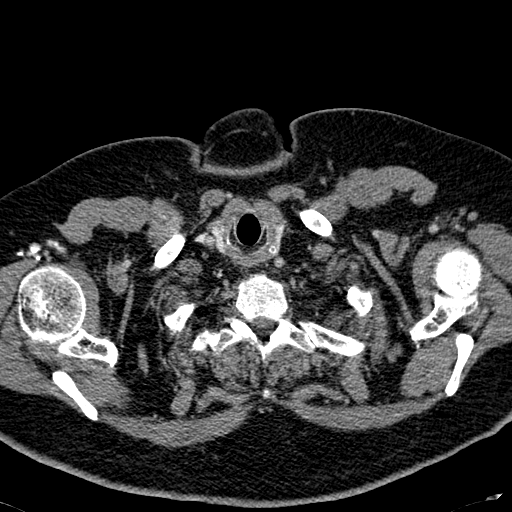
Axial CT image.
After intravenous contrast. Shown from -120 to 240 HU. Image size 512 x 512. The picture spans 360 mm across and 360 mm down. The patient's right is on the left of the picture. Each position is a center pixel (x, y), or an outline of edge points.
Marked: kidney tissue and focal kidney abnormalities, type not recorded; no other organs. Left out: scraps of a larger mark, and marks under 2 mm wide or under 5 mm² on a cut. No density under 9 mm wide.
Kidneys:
This slice is about 27 cm above the level of the kidneys and shows no kidney.